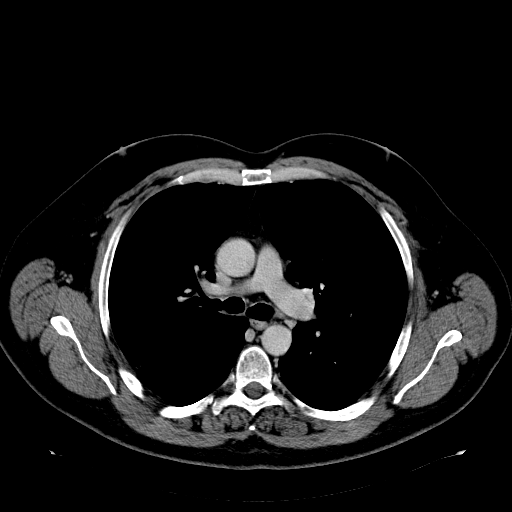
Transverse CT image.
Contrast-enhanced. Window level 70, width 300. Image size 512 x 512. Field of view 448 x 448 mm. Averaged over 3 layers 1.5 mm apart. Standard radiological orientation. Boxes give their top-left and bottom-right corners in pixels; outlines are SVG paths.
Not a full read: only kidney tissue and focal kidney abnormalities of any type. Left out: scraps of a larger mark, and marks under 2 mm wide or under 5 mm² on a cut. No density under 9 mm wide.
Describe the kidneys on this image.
The slice lies above the level of the kidneys, by about 18 cm; no kidney tissue is cut.